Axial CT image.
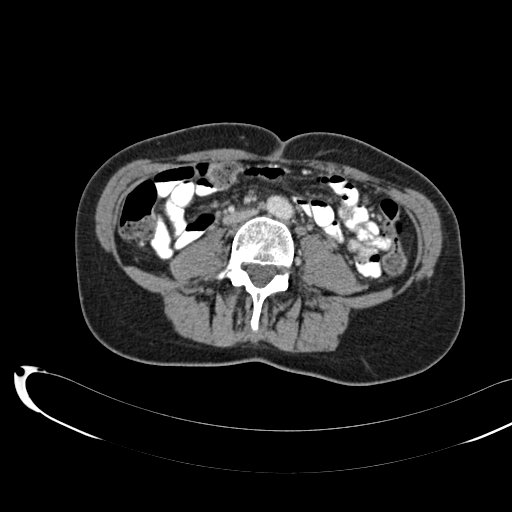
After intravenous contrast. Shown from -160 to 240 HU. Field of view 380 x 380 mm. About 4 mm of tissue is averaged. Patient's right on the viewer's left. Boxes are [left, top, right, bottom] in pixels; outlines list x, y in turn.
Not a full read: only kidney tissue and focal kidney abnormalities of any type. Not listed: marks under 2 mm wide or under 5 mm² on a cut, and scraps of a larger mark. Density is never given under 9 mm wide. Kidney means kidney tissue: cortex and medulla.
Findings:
No kidney is on this slice, which lies less than 3 cm below the level of the kidneys.